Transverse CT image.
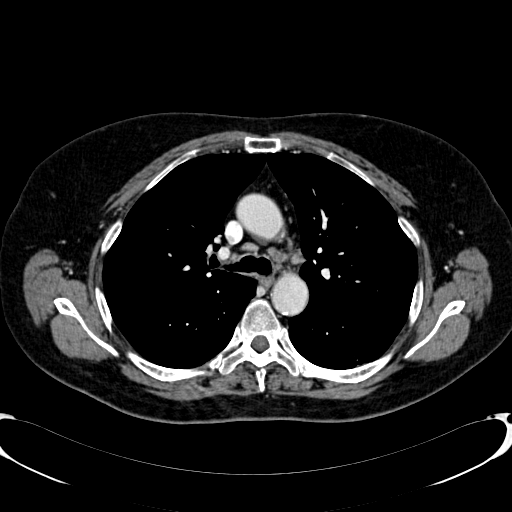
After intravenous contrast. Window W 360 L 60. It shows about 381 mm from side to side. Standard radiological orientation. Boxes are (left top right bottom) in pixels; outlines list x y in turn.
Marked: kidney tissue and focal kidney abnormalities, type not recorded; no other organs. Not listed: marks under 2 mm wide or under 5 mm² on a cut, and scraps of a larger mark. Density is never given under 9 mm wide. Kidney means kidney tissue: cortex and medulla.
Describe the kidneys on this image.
The slice lies above the level of the kidney, by roughly 17 cm; no kidney tissue is cut.